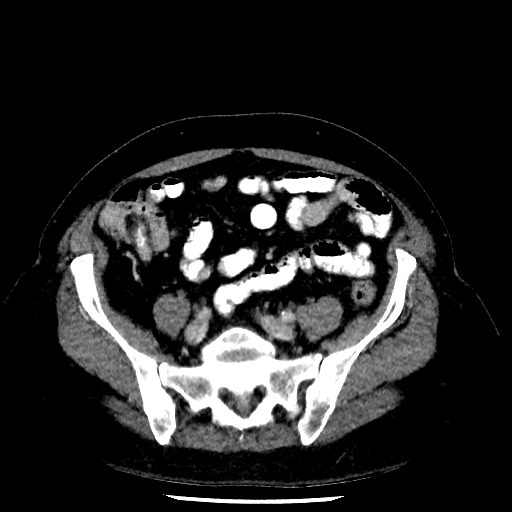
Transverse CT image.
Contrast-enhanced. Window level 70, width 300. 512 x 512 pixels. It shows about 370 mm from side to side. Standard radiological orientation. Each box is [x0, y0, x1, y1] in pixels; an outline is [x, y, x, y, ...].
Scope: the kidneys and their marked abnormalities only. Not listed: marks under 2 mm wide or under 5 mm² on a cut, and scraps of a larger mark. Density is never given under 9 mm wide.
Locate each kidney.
No kidney is on this slice, which lies roughly 4 cm below the level of the kidneys.
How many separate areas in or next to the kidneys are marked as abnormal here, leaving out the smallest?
None.